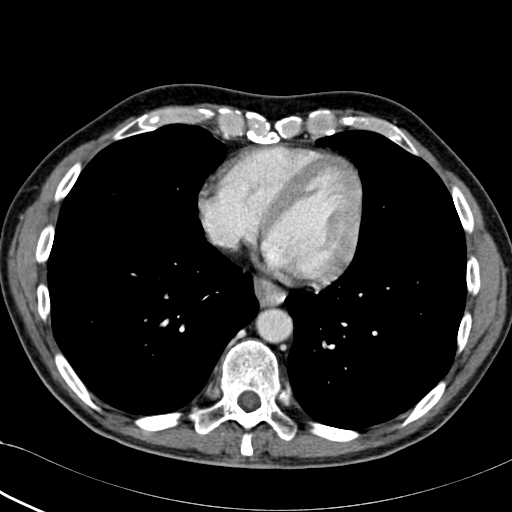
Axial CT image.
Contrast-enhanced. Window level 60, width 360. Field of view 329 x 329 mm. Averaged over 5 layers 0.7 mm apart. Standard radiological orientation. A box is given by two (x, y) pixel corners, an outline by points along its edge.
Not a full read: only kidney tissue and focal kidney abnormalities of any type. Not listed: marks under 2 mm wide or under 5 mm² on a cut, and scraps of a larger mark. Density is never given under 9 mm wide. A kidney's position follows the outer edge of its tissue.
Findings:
No kidney is on this slice, which lies about 8 cm above the level of the kidney.